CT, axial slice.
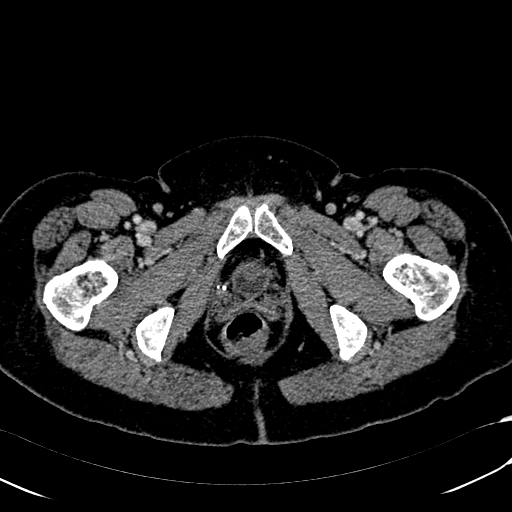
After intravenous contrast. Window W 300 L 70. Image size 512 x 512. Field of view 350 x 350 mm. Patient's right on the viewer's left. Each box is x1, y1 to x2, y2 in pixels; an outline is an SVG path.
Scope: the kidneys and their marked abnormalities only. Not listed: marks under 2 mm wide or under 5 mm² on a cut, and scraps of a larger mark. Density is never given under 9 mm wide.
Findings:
The slice lies below the level of the kidneys, by roughly 18 cm; no kidney tissue is cut.